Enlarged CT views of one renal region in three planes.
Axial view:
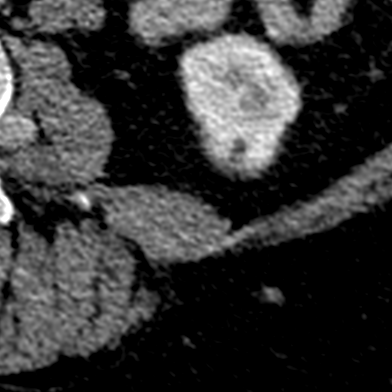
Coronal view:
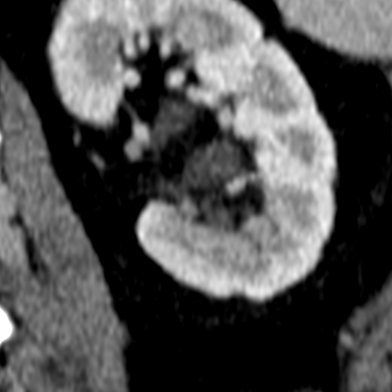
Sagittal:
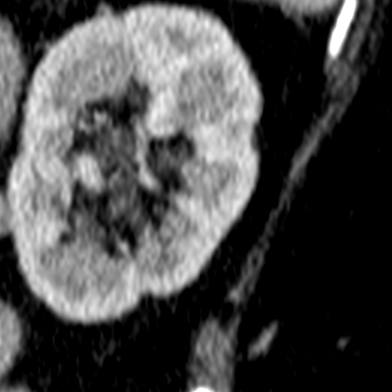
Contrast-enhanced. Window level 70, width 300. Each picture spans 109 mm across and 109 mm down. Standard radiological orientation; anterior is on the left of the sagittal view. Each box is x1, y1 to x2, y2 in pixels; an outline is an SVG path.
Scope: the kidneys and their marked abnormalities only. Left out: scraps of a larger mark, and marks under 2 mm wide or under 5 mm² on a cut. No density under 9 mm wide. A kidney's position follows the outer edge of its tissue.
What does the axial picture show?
Left kidney tissue: outline M235 34L250 37L268 46L284 64L285 68L291 72L300 90V107L290 130L282 135L279 141V149L272 163L253 173L237 172L234 168L226 170L217 164L210 163L200 145L197 120L192 118L188 110L185 84L182 80V60L190 46L208 40H216L220 37H231Z, at the level of its lower pole.
The left kidney has an abnormality of 8 x 5 mm, posterior part, at x1=228 y1=137 x2=253 y2=168; drawn on only a few slices.
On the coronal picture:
Left kidney tissue: outline M64 0H239L255 14L264 33L290 55L303 78L309 83L315 105L331 132L335 147L333 225L325 246L320 251L313 269L307 276L296 282L288 290L278 293L269 302H248L244 300L247 294L238 291L233 293L228 300L218 301L201 292L189 290L180 281L174 280L157 260L150 257L137 235V224L151 200L164 199L173 205L184 207L194 216L226 227L239 226L246 217L259 213L263 194L254 143L240 137L232 101L224 97L216 87L208 85L180 49L174 44L165 42L158 33L152 34L139 52L123 63L122 102L109 127L94 128L81 123L61 102L55 86L50 61L51 37L56 17Z (partly outside the picture).
- Area marked in the left renal sinus, at x1=143 y1=94 x2=195 y2=147; as with every area marked in the sinus, lesion and collecting system are not told apart.
- Marked area at the sinus of the left kidney, outline M208 140H232L237 142L228 153L235 158L233 172L211 184H188L183 182L180 176L173 178H165L163 175H183L187 170L186 165L177 160H169L178 158L190 151L196 150L201 144Z; seen only at its margin on this cut.
- Left renal abnormality, at point (240, 294); drawn on only a few slices.
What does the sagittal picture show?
Left kidney tissue: outline M149 2H163L208 13L213 19L222 24L245 57L251 72L256 78L261 94V117L256 137L259 157L257 180L251 187V192L242 208L241 215L226 231L200 273L188 283L184 290L175 292L165 299L160 292H144L141 294L144 299L142 302L124 317L110 324H67L62 322L55 313L38 299L32 291L30 283L25 279L21 270L14 226L7 205L8 178L22 143L25 103L31 94L34 77L45 52L64 33L69 32L78 23L90 20L98 13L125 12Z.
- Area marked in the left renal sinus, at x1=84 y1=127 x2=137 y2=170; only its edge is cut here.
- Marked area at the sinus of the left kidney, at x1=95 y1=186 x2=150 y2=207.
- Left renal abnormality, posterior lower pole, at point (152, 294); drawn on only a few slices.
Axial x1=228 y1=137 x2=253 y2=168, coronal point (240, 294) and sagittal point (152, 294) show the same abnormality: left kidney, posterior lower pole, 8 x 5 mm on the axial cut, marked on only a few slices.